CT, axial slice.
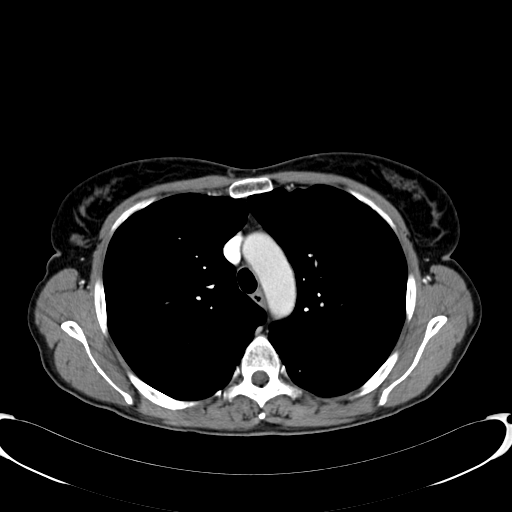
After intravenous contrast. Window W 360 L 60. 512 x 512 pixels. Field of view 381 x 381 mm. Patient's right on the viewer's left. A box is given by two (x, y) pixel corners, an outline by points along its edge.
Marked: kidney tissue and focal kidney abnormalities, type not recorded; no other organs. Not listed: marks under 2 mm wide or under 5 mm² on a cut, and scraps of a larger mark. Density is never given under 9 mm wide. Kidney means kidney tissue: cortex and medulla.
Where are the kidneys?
The slice lies above the level of the kidneys, by about 19 cm; no kidney tissue is cut.
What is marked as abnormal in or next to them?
None.